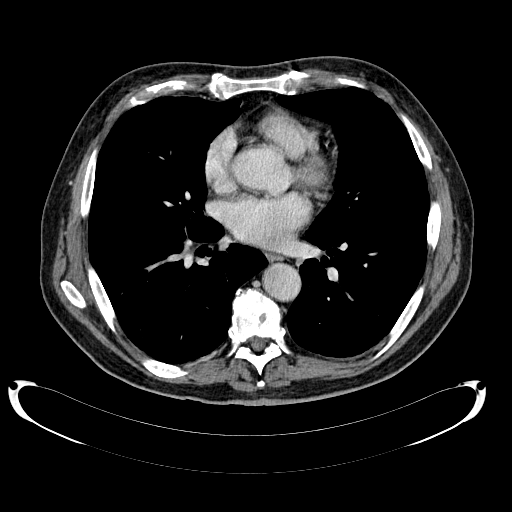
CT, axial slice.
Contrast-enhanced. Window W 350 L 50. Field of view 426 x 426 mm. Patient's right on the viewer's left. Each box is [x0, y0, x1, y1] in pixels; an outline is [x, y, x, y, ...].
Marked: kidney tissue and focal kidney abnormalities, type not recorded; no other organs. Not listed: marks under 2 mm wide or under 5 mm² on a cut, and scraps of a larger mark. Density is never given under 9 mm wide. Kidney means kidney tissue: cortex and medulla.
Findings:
The slice lies above the level of the kidneys, by roughly 11 cm; no kidney tissue is cut.